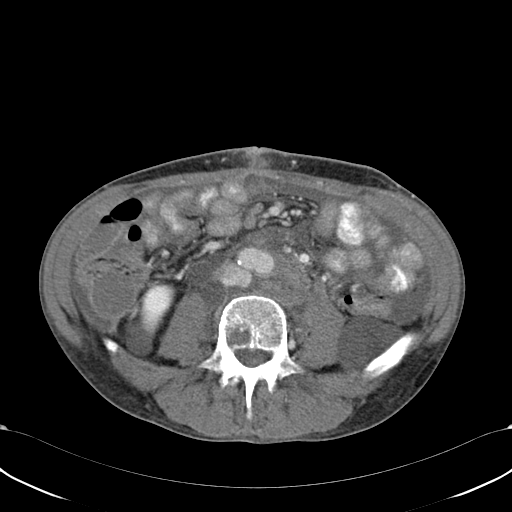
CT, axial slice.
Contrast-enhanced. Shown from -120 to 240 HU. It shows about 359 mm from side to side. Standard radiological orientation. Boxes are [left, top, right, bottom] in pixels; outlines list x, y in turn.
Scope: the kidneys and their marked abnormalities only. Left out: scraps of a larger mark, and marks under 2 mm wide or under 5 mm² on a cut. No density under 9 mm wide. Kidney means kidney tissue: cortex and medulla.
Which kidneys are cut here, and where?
Right kidney [142, 282, 176, 333], at the level of its lower third. The left kidney is not seen on this cut.
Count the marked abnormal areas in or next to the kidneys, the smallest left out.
None.
No abnormality is recorded in the right kidney on this cut.